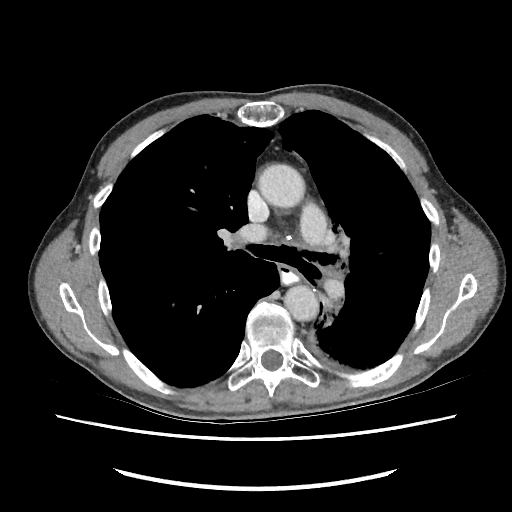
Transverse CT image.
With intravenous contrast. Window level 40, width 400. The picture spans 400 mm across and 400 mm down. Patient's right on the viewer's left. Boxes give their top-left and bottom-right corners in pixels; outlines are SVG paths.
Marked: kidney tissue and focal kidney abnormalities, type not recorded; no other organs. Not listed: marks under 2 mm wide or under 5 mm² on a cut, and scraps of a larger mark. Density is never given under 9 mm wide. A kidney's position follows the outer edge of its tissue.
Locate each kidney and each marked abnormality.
The slice lies above the level of the kidneys, by about 16 cm; no kidney tissue is cut.